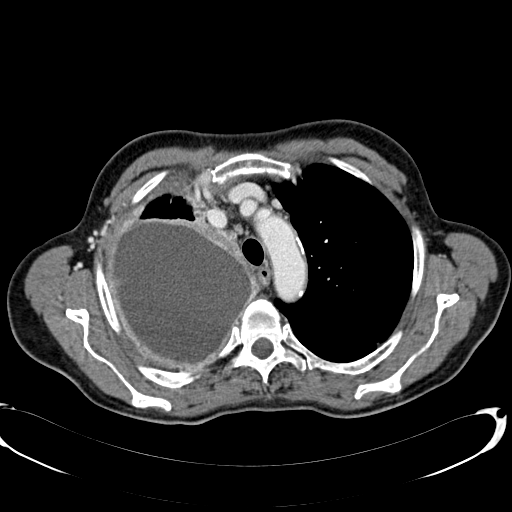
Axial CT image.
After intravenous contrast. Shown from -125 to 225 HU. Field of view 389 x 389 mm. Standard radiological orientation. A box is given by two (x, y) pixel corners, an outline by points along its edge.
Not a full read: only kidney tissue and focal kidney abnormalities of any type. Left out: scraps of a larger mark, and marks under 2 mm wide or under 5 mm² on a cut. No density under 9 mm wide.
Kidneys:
The slice lies above the level of the kidney, by roughly 22 cm; no kidney tissue is cut.